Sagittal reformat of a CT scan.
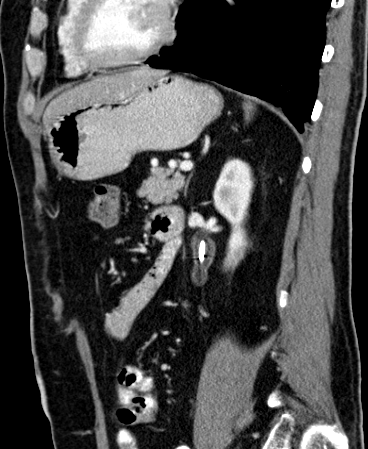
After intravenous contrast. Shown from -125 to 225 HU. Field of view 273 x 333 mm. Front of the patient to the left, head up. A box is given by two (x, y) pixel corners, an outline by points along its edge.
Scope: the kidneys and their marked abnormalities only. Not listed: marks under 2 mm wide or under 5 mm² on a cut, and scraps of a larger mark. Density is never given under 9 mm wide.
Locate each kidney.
Left kidney tissue: (211, 157)-(255, 268).
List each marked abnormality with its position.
No focal abnormality is marked in the left kidney on this image.